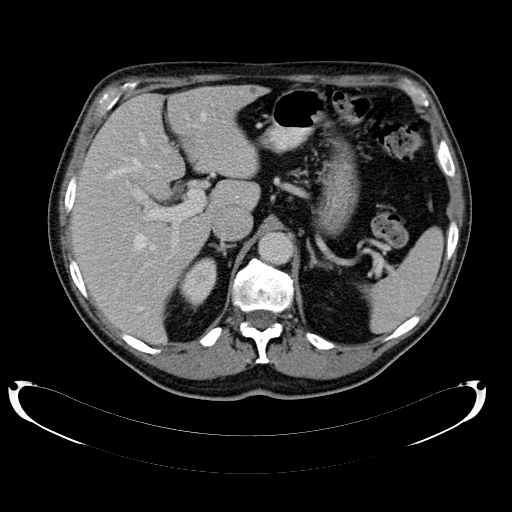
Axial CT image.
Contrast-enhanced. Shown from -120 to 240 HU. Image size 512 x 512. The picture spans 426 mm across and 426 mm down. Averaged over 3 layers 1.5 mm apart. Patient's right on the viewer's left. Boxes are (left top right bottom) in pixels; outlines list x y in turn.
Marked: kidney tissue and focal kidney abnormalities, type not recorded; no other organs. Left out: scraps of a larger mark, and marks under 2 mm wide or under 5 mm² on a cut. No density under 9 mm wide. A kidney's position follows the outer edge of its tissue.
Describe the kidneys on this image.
Right kidney tissue: outline (206 258 210 258 215 261 216 283 207 298 203 302 193 303 183 294 182 281 185 274 196 263); the slice crosses its upper pole. The left kidney is not seen on this cut.
No lesion is recorded in the right kidney on this cut.